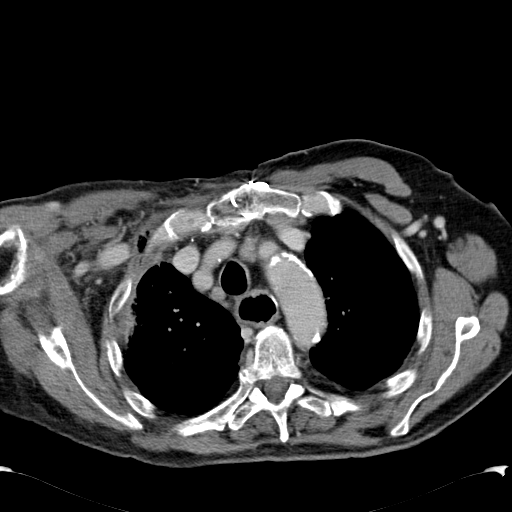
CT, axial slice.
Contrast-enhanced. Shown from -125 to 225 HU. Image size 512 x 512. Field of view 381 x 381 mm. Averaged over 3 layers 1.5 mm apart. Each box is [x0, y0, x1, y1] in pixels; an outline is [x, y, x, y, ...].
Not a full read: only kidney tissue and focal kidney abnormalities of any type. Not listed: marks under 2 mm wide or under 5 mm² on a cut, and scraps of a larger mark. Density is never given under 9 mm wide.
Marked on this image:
The slice lies above the level of the kidneys, by roughly 21 cm; no kidney tissue is cut.